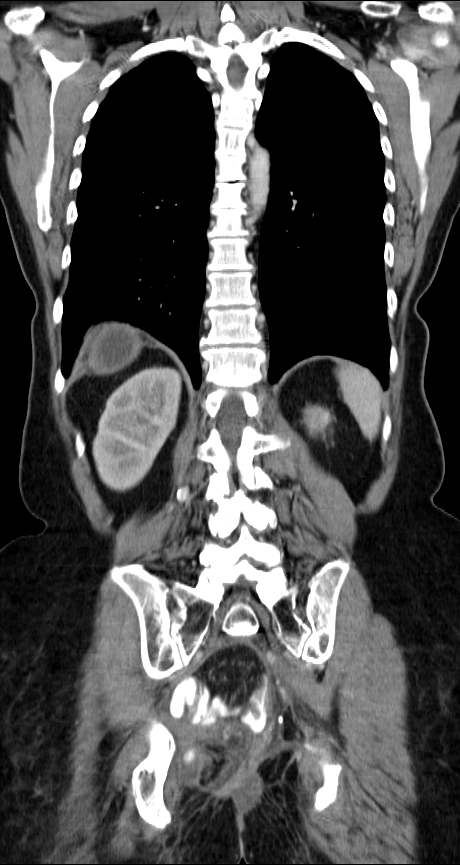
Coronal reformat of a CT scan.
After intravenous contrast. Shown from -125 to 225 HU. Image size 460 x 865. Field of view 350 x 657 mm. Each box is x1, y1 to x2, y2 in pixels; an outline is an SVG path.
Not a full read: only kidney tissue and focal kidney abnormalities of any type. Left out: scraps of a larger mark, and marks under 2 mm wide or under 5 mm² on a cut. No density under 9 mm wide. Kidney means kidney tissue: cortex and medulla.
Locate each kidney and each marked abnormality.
The right renal parenchyma is at x1=92 y1=365 x2=183 y2=490. The left renal parenchyma is at x1=304 y1=406 x2=333 y2=435.
No focal abnormality is marked in either kidney on this image.